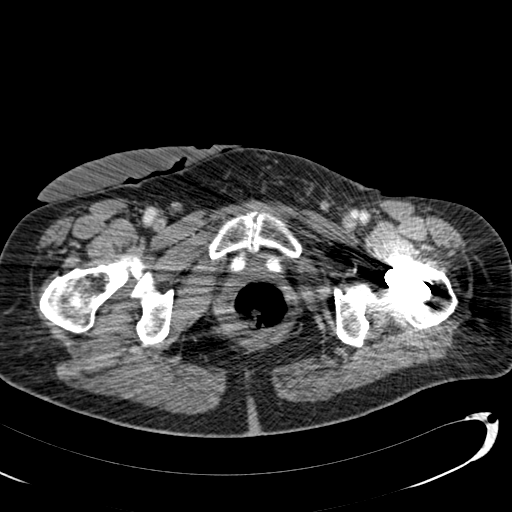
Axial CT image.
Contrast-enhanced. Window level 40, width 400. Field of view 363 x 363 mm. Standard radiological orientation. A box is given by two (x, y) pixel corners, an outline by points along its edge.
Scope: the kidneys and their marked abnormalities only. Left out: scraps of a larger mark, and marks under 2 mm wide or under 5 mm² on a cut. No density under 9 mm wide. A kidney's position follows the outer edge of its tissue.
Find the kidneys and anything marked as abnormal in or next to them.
The slice lies below the level of the kidneys, by about 15 cm; no kidney tissue is cut.